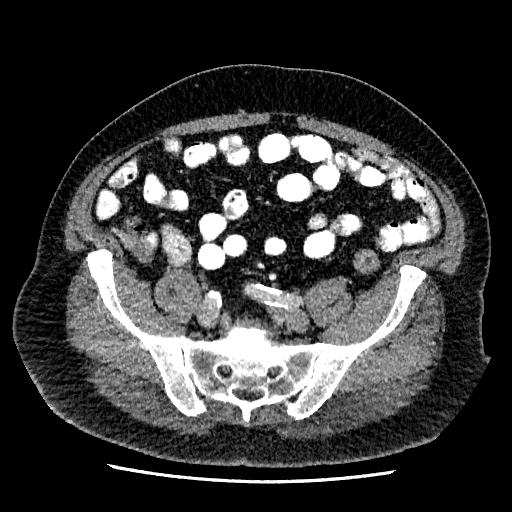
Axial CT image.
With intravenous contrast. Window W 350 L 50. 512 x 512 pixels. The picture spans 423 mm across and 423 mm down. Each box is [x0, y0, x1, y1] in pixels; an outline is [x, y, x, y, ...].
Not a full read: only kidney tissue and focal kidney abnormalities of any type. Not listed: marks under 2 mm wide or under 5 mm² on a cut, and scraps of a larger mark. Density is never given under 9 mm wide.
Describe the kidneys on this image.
This slice is roughly 5 cm below the level of the kidneys and shows no kidney.